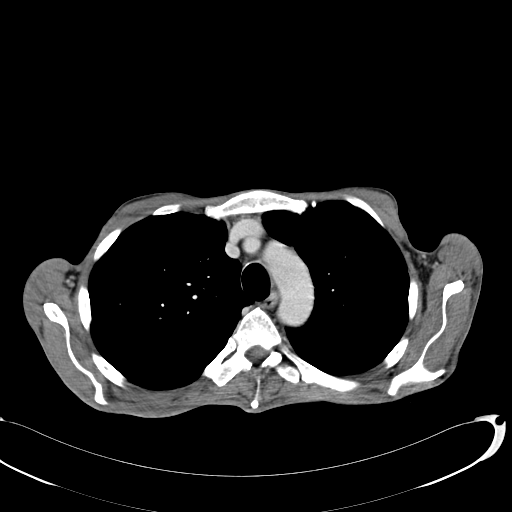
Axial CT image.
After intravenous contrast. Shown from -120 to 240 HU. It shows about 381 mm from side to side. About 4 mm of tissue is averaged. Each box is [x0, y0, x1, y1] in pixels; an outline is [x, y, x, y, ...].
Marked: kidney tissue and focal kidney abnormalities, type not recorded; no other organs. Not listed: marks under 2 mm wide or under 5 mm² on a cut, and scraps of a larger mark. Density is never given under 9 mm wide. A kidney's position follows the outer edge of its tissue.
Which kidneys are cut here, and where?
No kidney is on this slice, which lies roughly 26 cm above the level of the kidney.
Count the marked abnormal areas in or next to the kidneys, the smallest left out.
None.